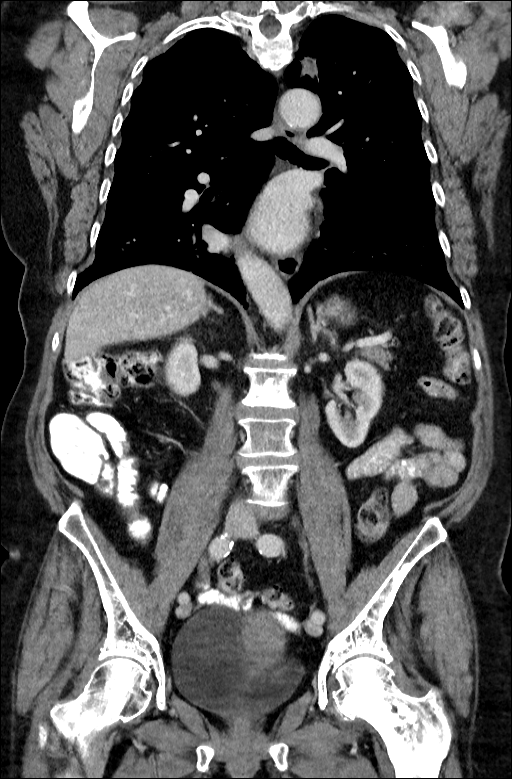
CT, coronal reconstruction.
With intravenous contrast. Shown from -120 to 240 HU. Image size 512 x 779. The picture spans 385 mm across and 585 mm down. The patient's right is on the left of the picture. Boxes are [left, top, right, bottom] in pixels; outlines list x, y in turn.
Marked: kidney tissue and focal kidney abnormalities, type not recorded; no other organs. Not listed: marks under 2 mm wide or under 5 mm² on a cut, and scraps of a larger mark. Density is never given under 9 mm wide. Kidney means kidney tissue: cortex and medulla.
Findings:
The right renal parenchyma is at [162, 339, 203, 396]. The left renal parenchyma is at [324, 358, 386, 448].
No lesion is recorded in either kidney on this cut.